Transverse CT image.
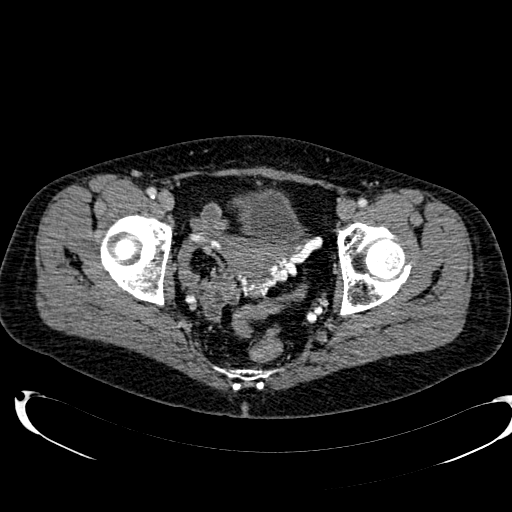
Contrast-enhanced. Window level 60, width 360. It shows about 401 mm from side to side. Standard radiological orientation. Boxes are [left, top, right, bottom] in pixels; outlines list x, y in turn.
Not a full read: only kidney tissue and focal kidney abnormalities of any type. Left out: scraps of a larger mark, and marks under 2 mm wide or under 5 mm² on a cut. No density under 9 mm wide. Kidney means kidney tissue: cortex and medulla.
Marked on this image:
This slice is roughly 12 cm below the level of the kidneys and shows no kidney.